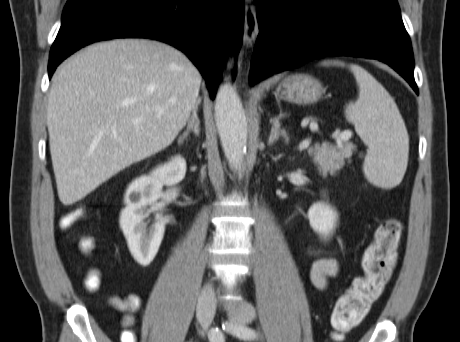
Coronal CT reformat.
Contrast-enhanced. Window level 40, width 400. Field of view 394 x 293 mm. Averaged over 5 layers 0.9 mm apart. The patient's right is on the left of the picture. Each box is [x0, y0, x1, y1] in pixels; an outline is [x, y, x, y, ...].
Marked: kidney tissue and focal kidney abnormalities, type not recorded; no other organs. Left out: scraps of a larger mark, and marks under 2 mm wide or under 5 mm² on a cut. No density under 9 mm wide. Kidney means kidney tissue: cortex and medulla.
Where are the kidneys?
Right kidney tissue: outline [174, 156, 182, 156, 186, 163, 186, 171, 183, 179, 173, 186, 166, 186, 164, 184, 157, 199, 157, 204, 160, 207, 148, 207, 144, 209, 141, 214, 141, 220, 144, 226, 149, 226, 151, 228, 153, 226, 156, 221, 156, 216, 160, 215, 164, 227, 163, 237, 158, 251, 148, 266, 142, 266, 134, 258, 122, 230, 121, 215, 124, 207, 124, 200, 128, 198, 132, 203, 137, 203, 142, 197, 141, 194, 138, 192, 128, 193, 128, 187, 136, 179, 147, 175, 159, 166, 165, 164]. Left kidney [306, 200, 339, 237].
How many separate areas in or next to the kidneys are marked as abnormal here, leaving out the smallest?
One.
- The right kidney has an abnormality of 12 x 11 mm, middle third, at [127, 190, 143, 205]; attenuation near 15 HU, hypodense to the adjacent parenchyma (135 HU).
The left kidney shows no marked abnormality here.